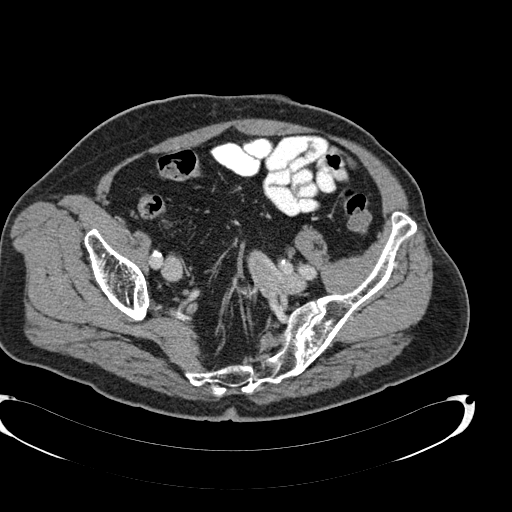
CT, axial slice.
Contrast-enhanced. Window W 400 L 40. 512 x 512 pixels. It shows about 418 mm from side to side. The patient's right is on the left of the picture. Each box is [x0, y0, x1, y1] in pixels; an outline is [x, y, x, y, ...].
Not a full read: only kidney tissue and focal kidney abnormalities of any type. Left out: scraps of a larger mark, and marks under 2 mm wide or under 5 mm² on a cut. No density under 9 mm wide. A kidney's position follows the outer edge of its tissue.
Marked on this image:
This slice is roughly 9 cm below the level of the kidneys and shows no kidney.